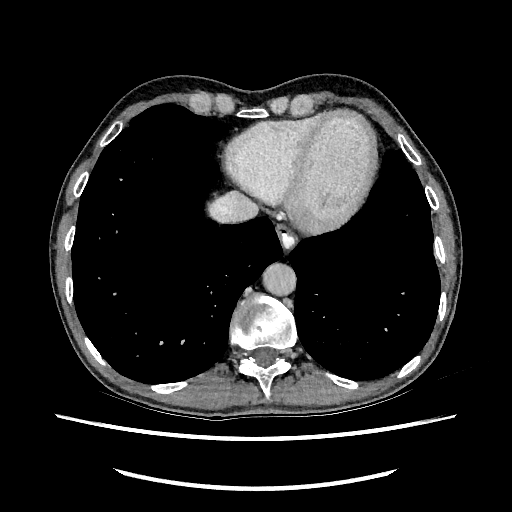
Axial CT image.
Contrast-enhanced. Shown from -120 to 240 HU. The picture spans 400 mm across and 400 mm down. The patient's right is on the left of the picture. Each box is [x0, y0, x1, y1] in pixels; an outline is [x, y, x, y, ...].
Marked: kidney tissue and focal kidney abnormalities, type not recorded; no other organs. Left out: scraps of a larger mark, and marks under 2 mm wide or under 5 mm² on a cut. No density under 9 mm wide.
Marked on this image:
No kidney is on this slice, which lies roughly 3 cm above the level of the kidneys.